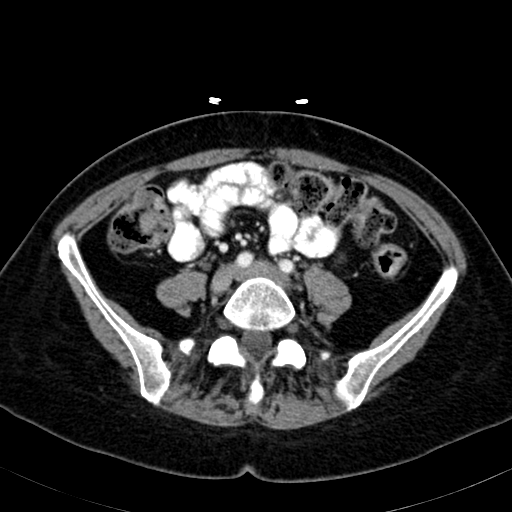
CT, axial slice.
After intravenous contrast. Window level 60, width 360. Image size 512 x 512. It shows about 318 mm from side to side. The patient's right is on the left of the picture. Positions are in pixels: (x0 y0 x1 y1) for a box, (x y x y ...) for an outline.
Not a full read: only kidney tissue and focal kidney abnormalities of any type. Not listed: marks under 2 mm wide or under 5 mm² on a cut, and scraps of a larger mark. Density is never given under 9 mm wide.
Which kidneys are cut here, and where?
The slice lies below the level of the kidneys, by about 6 cm; no kidney tissue is cut.
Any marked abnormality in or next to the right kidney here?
No.
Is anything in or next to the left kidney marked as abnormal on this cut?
No.